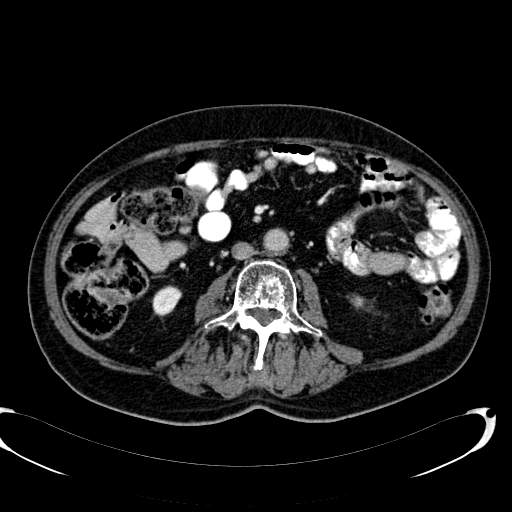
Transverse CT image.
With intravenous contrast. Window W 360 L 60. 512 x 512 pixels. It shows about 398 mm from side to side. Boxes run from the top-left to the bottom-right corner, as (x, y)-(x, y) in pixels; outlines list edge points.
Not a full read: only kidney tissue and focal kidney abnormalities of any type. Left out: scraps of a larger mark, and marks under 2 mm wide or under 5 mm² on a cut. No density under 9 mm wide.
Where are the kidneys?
Right kidney tissue: (150, 285)-(183, 318); the slice crosses its lower pole. Left kidney (351, 294)-(367, 310).
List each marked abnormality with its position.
No focal abnormality is recorded in either kidney on this cut.